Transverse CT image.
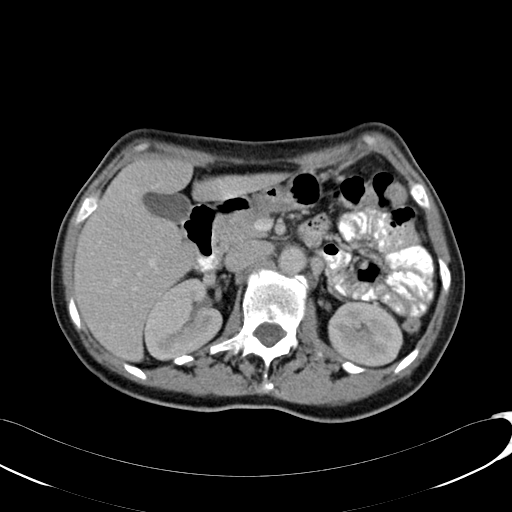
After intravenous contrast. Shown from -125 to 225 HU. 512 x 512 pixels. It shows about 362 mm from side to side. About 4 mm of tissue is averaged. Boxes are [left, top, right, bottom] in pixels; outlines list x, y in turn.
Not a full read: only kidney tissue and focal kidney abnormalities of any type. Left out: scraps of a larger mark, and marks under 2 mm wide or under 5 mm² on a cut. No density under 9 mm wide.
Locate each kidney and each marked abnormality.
Right kidney [144, 277, 224, 363], cut through its interpolar region. The left renal parenchyma is at [326, 300, 405, 368].
No abnormality is recorded in either kidney on this cut.